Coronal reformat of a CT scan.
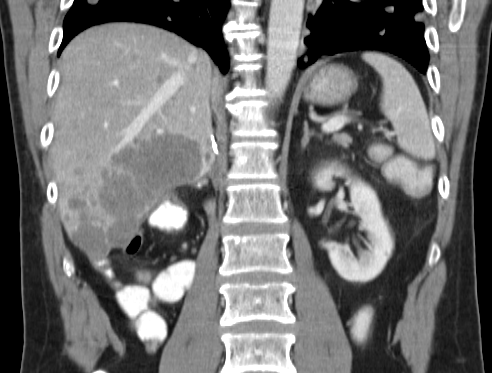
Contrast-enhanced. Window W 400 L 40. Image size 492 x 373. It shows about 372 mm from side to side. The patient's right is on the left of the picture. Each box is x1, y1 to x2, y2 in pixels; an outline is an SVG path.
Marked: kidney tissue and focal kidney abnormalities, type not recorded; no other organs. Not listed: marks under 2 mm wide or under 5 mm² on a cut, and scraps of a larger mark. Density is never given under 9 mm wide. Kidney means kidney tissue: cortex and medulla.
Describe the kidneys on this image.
The right kidney is not seen on this cut. Left kidney tissue: outline M323 165H340L345 169L349 177L358 179L369 185L378 197L381 205L382 214L392 233V255L382 272L373 280L366 283H354L345 280L333 267L330 260L328 253V249L330 248H349L353 254L356 256L359 251L365 248L366 233L361 226L360 218L352 206L351 190L349 188L346 177L335 176L332 179V187L329 190L324 191L316 187L315 173L317 169H319Z.